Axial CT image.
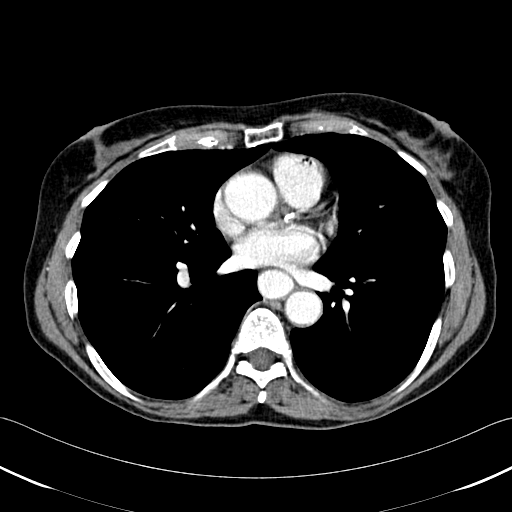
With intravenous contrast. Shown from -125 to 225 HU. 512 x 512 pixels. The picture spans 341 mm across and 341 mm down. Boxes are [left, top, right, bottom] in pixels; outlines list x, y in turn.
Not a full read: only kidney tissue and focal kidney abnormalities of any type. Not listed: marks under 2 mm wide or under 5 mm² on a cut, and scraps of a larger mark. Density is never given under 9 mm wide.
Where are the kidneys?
This slice is about 9 cm above the level of the kidneys and shows no kidney.
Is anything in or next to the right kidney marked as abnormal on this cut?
No.
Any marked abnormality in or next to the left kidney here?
No.